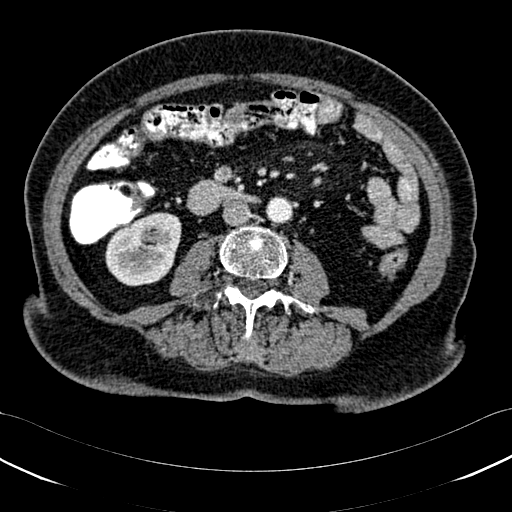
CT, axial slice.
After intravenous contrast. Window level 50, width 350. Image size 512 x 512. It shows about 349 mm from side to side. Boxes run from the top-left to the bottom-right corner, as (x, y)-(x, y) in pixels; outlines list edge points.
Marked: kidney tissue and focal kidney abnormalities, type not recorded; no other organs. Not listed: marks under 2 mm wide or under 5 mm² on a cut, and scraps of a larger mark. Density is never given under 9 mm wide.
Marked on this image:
The right renal parenchyma is at (104, 211)-(184, 288), cut through its lower pole. The left kidney ends at about this level.